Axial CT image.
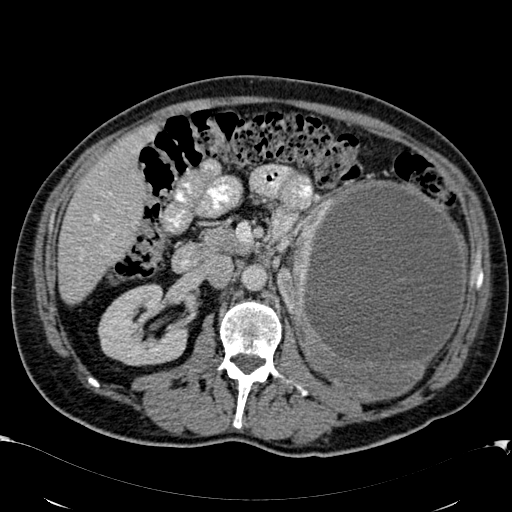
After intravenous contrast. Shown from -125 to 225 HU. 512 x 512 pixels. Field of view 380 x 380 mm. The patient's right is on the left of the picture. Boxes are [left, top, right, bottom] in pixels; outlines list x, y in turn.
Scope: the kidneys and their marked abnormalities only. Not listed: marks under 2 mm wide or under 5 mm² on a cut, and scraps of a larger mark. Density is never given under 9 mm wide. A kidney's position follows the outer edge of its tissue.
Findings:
Right kidney [98, 282, 189, 366]; the slice crosses its mid portion. Left kidney tissue: outline [344, 185, 348, 186, 335, 196, 325, 208, 313, 234, 303, 278, 303, 314, 317, 334, 322, 344, 330, 351, 343, 357, 352, 364, 377, 368, 388, 368, 397, 365, 415, 363, 430, 357, 420, 375, 406, 391, 394, 398, 384, 401, 360, 401, 353, 399, 335, 387, 311, 366, 303, 352, 300, 341, 288, 313, 287, 306, 279, 290, 278, 285, 278, 273, 279, 276, 280, 269, 282, 269, 287, 263, 287, 267, 288, 267, 290, 249, 306, 218, 315, 205, 323, 197].
[{"finding": "focal lesion", "kidney": "left", "size": "140 x 130 mm", "density": "attenuation near 15 HU, close to water in density", "location": "outline [375, 180, 388, 180, 390, 182, 398, 184, 409, 185, 434, 202, 451, 219, 457, 230, 459, 230, 460, 241, 463, 244, 466, 259, 467, 287, 463, 308, 456, 322, 454, 330, 447, 342, 445, 341, 442, 343, 431, 356, 419, 362, 398, 365, 389, 368, 376, 368, 351, 364, 342, 357, 332, 353, 322, 345, 317, 335, 303, 315, 303, 277, 313, 233, 322, 212, 333, 197, 346, 187, 350, 185]"}]
The right kidney shows no marked focal lesion here.